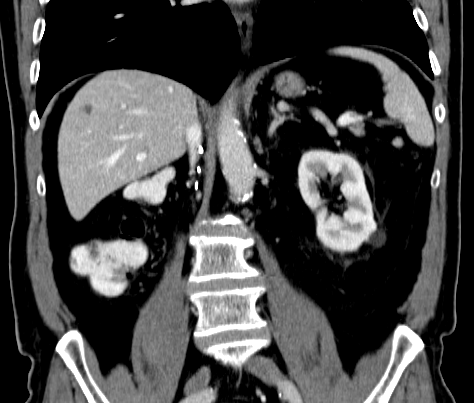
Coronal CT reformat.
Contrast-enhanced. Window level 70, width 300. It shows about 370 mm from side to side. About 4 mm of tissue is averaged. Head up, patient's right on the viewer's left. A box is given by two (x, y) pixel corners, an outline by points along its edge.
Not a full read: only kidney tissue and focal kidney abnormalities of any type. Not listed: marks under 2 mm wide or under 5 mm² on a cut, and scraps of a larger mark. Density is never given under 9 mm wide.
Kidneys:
There is no right kidney. Left kidney tissue: outline (311, 149) (328, 150) (335, 154) (349, 154) (361, 165) (367, 191) (369, 192) (372, 204) (374, 219) (378, 230) (370, 237) (368, 241) (365, 242) (355, 251) (340, 253) (338, 251) (330, 249) (326, 247) (317, 236) (316, 216) (303, 199) (298, 186) (299, 162) (302, 158) (302, 155) (307, 150).
15 by 12 mm abnormality of the left kidney, lateral part, at (369, 229)-(388, 247); mean about -5 HU, close to water in density, hypodense to the adjacent parenchyma (170 HU).